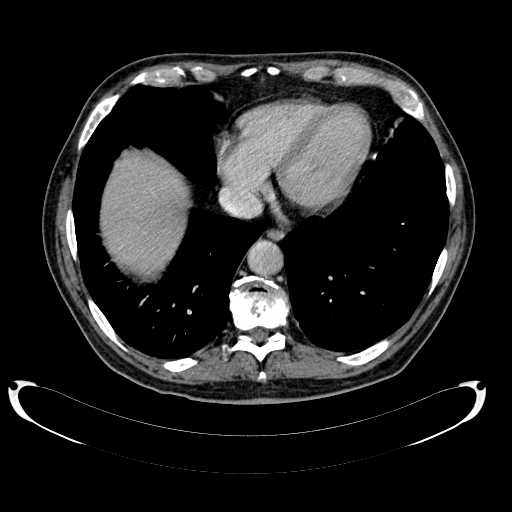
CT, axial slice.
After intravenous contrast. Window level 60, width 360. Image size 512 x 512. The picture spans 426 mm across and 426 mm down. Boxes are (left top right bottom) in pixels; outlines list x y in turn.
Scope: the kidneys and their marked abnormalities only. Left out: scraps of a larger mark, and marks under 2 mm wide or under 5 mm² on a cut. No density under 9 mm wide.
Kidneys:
This slice is about 6 cm above the level of the kidneys and shows no kidney.